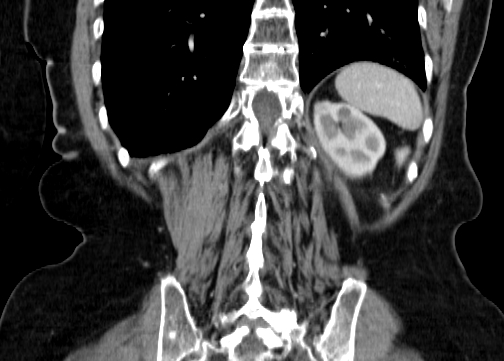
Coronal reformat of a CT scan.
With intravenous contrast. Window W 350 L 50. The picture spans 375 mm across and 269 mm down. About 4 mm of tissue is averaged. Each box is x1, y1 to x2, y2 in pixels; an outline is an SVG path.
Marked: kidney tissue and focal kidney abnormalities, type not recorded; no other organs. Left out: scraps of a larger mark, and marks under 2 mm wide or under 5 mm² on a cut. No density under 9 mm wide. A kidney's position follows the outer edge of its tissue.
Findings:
The right kidney is not seen on this cut. Left kidney x1=312 y1=100 x2=388 y2=177.
Focal abnormality of the left kidney, upper pole, 8 x 6 mm, at x1=339 y1=106 x2=352 y2=116.